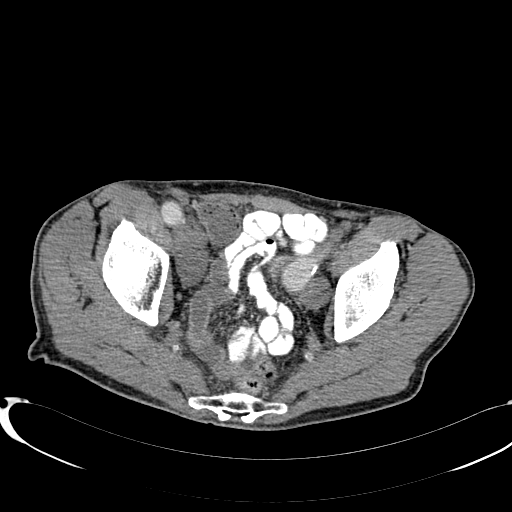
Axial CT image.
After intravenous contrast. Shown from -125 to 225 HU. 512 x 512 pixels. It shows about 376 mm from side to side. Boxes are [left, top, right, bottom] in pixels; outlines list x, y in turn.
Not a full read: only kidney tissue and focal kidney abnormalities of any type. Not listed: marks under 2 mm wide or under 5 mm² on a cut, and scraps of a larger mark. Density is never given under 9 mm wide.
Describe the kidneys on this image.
This slice is roughly 15 cm below the level of the kidneys and shows no kidney.